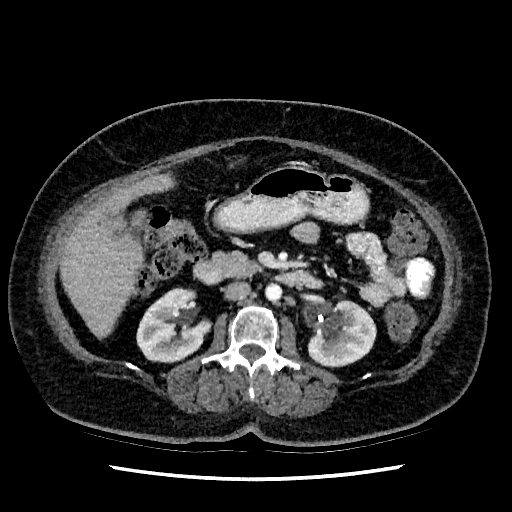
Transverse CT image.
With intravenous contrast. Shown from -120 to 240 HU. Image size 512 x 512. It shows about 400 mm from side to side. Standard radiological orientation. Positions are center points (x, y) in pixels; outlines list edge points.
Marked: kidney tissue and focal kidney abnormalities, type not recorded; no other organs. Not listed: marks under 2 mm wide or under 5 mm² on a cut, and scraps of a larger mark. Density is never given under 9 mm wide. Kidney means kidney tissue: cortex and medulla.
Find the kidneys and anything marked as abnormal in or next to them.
Right kidney tissue: outline (173, 289) (187, 289) (188, 291) (193, 291) (196, 293) (195, 301) (193, 302) (195, 302) (193, 305) (189, 302) (186, 307) (180, 309) (178, 316) (173, 317) (168, 321) (169, 323) (174, 324) (175, 337) (178, 338) (180, 333) (184, 329) (192, 328) (193, 326) (199, 324) (201, 321) (204, 320) (209, 321) (210, 329) (204, 336) (203, 344) (202, 343) (201, 346) (195, 352) (185, 357) (183, 360) (147, 360) (146, 357) (143, 355) (142, 350) (139, 348) (137, 340) (137, 332) (142, 317) (145, 315) (148, 308) (153, 305) (157, 300) (164, 296) (166, 293) (172, 291), cut through its middle third. Left kidney tissue: outline (341, 301) (350, 301) (356, 303) (357, 305) (364, 308) (367, 311) (375, 324) (375, 341) (373, 347) (366, 356) (350, 365) (321, 365) (312, 358) (309, 352) (309, 343) (312, 338) (318, 335) (323, 335) (327, 340) (333, 339) (339, 336) (341, 332) (343, 320) (339, 315) (337, 304); the slice crosses its middle third.
No focal abnormality is marked in either kidney on this image.